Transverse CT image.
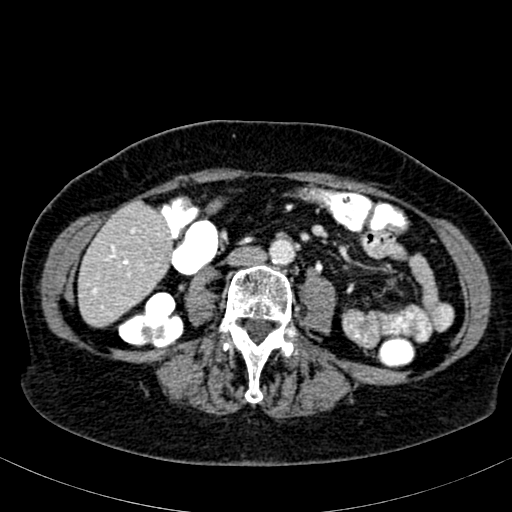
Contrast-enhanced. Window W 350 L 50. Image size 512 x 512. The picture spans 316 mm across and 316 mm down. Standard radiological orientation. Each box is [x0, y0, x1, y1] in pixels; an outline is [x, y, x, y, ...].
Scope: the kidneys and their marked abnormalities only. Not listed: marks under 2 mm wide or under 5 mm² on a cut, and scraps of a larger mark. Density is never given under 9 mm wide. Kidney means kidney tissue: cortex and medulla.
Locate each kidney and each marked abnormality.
The slice lies below the level of the kidneys, by less than 3 cm; no kidney tissue is cut.